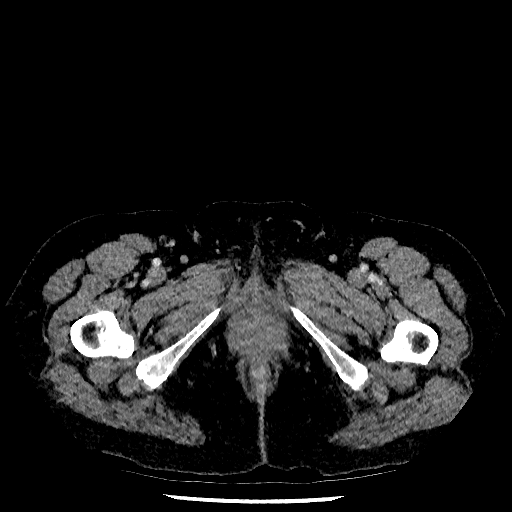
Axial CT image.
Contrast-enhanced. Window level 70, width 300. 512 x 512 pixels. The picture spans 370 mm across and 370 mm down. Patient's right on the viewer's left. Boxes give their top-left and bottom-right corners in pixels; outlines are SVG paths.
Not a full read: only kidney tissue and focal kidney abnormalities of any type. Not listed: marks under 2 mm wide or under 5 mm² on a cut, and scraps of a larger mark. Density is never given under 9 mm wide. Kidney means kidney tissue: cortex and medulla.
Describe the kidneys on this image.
This slice is about 20 cm below the level of the kidneys and shows no kidney.